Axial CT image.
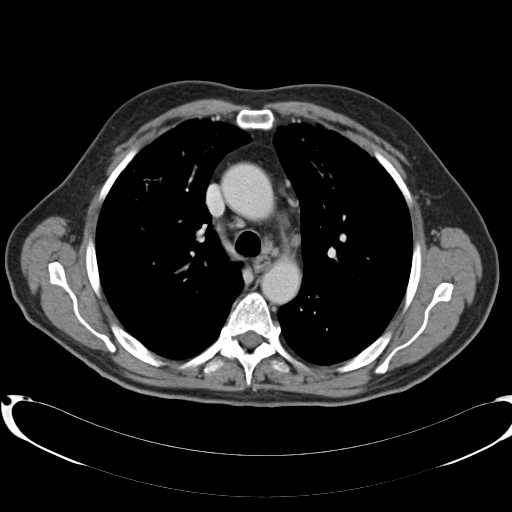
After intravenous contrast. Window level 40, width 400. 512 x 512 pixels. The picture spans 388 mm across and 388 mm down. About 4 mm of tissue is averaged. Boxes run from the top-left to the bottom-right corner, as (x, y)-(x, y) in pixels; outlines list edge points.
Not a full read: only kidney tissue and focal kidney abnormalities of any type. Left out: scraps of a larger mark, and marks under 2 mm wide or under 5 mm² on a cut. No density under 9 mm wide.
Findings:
The slice lies above the level of the kidneys, by roughly 21 cm; no kidney tissue is cut.